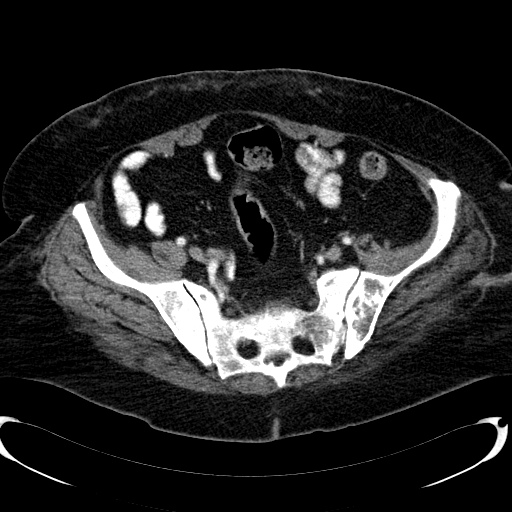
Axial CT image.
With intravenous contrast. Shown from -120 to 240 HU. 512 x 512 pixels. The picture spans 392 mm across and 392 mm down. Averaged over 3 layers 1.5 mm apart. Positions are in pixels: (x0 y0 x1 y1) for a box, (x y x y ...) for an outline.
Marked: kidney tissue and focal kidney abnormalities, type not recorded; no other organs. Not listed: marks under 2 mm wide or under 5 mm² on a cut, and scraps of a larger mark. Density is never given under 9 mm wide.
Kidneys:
This slice is roughly 11 cm below the level of the kidneys and shows no kidney.